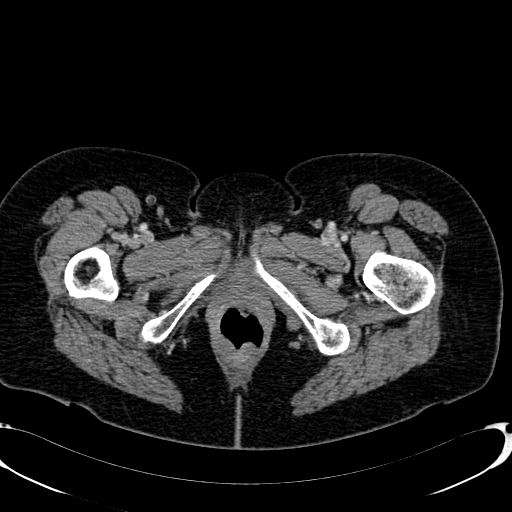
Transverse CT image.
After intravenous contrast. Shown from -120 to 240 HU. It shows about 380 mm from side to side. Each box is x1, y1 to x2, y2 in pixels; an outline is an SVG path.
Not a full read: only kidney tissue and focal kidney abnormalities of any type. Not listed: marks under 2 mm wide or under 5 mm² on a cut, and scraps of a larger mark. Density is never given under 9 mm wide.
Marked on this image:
No kidney is on this slice, which lies roughly 21 cm below the level of the kidneys.